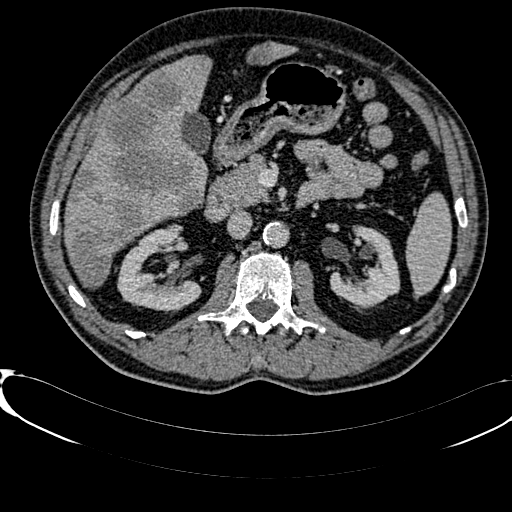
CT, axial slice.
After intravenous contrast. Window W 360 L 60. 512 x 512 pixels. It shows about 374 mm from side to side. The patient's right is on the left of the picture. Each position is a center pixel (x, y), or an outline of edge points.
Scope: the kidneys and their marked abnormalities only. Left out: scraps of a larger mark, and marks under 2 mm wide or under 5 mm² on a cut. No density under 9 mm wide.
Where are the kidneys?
Right kidney tissue: outline (172, 226) (182, 227) (182, 230) (179, 232) (179, 240) (173, 242) (171, 245) (160, 246) (159, 249) (155, 253) (153, 253) (142, 265) (141, 271) (153, 275) (155, 277) (156, 284) (160, 286) (178, 286) (186, 281) (196, 283) (200, 289) (199, 297) (193, 303) (174, 310) (158, 310) (156, 308) (145, 307) (144, 305) (131, 303) (126, 297) (124, 299) (123, 294) (118, 289) (118, 283) (120, 276) (120, 268) (122, 267) (123, 261) (125, 260) (126, 256) (129, 254) (131, 249) (135, 248) (144, 239) (146, 235) (154, 233) (157, 230) (169, 229), cut through its interpolar region. Left kidney tissue: outline (358, 226) (378, 231) (379, 233) (386, 235) (389, 238) (393, 245) (394, 256) (396, 257) (397, 269) (400, 279) (400, 289) (396, 294) (388, 297) (382, 303) (371, 305) (370, 307) (360, 307) (359, 305) (350, 303) (345, 298) (338, 296) (331, 289) (330, 283) (331, 275) (333, 274) (340, 274) (347, 282) (355, 283) (359, 281) (365, 281) (367, 278) (367, 271) (370, 268) (377, 268) (381, 266) (381, 261) (379, 260) (378, 254) (372, 249) (369, 244) (367, 244) (355, 232) (356, 227), at the level of its interpolar region.
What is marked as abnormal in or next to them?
- Marked area at the sinus of the left kidney, at center (366, 250); lesion or part of the collecting system, not told apart; average density 5 HU, near water density.
The right kidney shows no marked focal abnormality here.